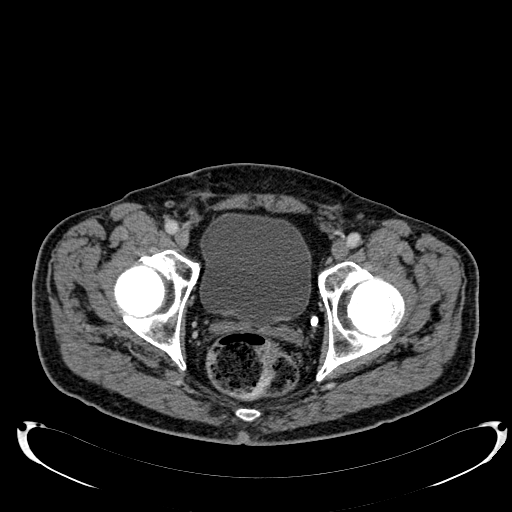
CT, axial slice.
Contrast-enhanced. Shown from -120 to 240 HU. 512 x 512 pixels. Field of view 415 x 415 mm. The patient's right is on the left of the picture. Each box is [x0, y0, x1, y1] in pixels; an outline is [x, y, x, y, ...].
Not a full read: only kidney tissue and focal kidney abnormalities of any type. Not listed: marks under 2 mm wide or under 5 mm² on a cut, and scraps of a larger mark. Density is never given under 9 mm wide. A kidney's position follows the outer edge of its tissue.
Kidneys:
This slice is about 15 cm below the level of the kidneys and shows no kidney.